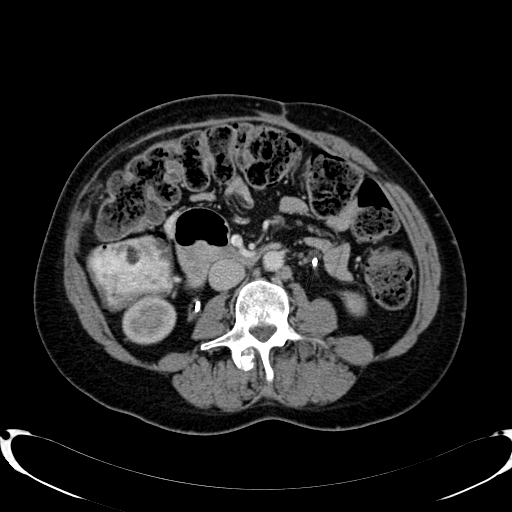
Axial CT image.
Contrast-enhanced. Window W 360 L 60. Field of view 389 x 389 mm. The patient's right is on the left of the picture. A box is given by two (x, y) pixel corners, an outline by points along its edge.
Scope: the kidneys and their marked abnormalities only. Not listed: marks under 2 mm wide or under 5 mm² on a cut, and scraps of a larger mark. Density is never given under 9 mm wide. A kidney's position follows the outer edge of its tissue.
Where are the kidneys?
Right kidney tissue: outline (145, 297) (159, 297) (160, 299) (165, 300) (169, 304) (171, 304) (175, 308) (176, 312) (174, 328) (165, 338) (163, 338) (161, 341) (155, 342) (154, 344) (137, 344) (136, 342) (129, 340) (126, 336) (124, 329) (124, 316) (130, 304) (132, 304) (134, 301) (144, 299); the slice crosses its lower pole. Left kidney tissue: outline (346, 291) (355, 292) (356, 294) (359, 294) (365, 297) (366, 301) (366, 313) (365, 315) (362, 316) (351, 315) (349, 310) (346, 308) (344, 300) (342, 299) (342, 294), at the level of its lower pole.
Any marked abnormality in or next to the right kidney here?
No. No focal abnormality is marked in the right kidney on this image.
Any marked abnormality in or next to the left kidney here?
No. No focal lesion is recorded in the left kidney on this cut.